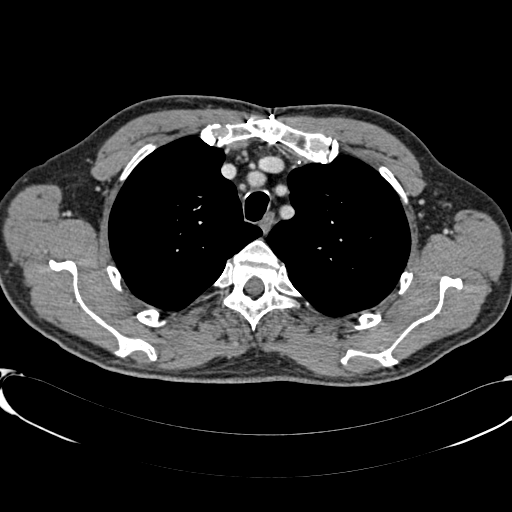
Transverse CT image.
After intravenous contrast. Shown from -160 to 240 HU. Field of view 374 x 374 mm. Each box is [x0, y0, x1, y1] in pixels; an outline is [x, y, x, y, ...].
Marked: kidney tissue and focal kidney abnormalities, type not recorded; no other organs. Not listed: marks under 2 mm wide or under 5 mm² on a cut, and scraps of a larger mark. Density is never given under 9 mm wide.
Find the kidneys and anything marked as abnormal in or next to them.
This slice is about 21 cm above the level of the kidneys and shows no kidney.